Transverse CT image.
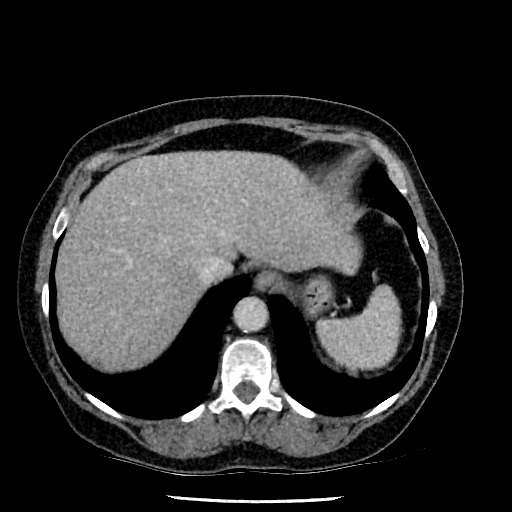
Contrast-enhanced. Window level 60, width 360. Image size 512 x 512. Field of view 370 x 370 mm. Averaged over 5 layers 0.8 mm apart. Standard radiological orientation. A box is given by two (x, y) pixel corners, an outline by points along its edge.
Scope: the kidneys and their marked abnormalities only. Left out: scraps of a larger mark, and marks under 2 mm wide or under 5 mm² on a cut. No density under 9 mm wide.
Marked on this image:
This slice is about 3 cm above the level of the kidneys and shows no kidney.